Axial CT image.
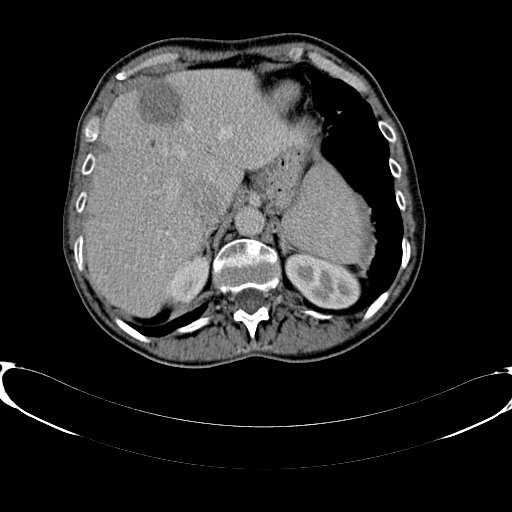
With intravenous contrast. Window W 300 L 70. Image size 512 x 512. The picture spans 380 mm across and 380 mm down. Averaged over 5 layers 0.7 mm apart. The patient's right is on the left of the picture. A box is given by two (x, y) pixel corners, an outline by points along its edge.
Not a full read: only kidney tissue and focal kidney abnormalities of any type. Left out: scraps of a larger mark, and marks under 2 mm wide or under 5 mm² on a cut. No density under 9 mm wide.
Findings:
Right kidney tissue: outline (199, 256) (205, 256) (209, 260) (208, 276) (202, 291) (199, 293) (197, 298) (189, 305) (183, 305) (182, 303) (180, 303) (177, 306) (168, 305) (166, 302) (166, 287) (168, 282) (179, 268) (181, 268) (183, 265) (187, 263) (190, 263); the slice crosses its upper third. Left kidney tissue: outline (295, 255) (314, 257) (329, 262) (349, 272) (355, 278) (359, 286) (359, 291) (356, 298) (346, 305) (349, 307) (339, 309) (323, 308) (316, 305) (300, 291) (289, 279) (286, 273) (286, 264) (288, 260); the slice crosses its upper third.
No lesion is recorded in either kidney on this cut.